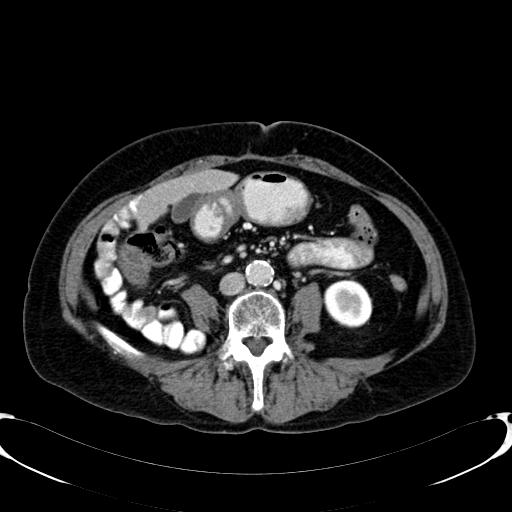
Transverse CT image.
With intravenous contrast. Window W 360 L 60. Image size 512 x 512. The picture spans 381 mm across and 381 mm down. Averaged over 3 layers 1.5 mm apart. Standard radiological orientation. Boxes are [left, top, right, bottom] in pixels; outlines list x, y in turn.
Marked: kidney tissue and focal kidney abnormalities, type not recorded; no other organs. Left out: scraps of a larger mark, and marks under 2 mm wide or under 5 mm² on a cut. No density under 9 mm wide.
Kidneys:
No right kidney on this image. Left kidney tissue: outline [341, 281, 356, 282, 357, 284, 363, 286, 363, 288, 366, 290, 371, 300, 371, 314, 370, 318, 366, 323, 358, 325, 357, 327, 349, 327, 348, 325, 341, 324, 329, 313, 327, 305, 325, 304, 325, 294, 333, 284]; the slice crosses its lower pole.
No focal abnormality is marked in the left kidney on this image.